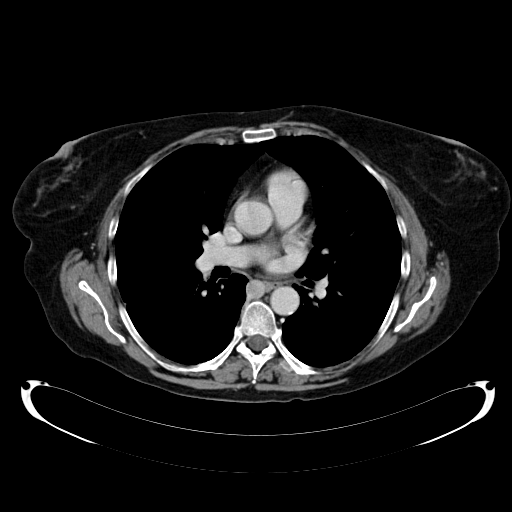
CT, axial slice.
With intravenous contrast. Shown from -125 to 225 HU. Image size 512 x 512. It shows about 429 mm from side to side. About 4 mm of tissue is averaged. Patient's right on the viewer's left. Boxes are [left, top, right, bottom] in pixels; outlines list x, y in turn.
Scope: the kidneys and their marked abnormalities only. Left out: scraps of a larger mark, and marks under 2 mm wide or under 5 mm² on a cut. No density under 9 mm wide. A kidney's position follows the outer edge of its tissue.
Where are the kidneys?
This slice is roughly 13 cm above the level of the kidney and shows no kidney.
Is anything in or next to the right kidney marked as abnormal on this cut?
No.
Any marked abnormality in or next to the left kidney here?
No.